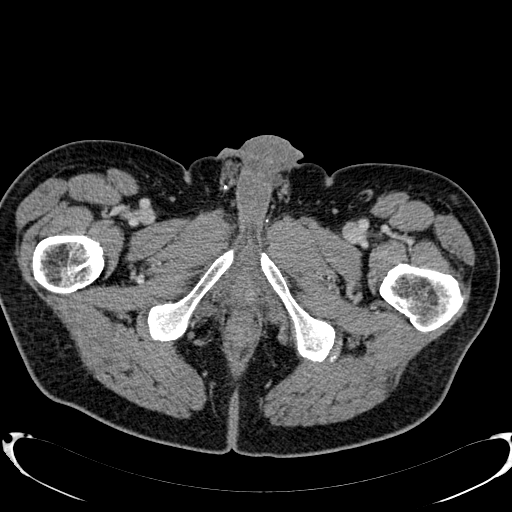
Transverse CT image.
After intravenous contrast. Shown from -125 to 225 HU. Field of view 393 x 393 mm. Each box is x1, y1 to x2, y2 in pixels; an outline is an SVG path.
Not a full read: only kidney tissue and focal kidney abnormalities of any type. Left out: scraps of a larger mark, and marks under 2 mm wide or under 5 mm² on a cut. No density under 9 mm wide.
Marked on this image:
No kidney is on this slice, which lies about 22 cm below the level of the kidneys.